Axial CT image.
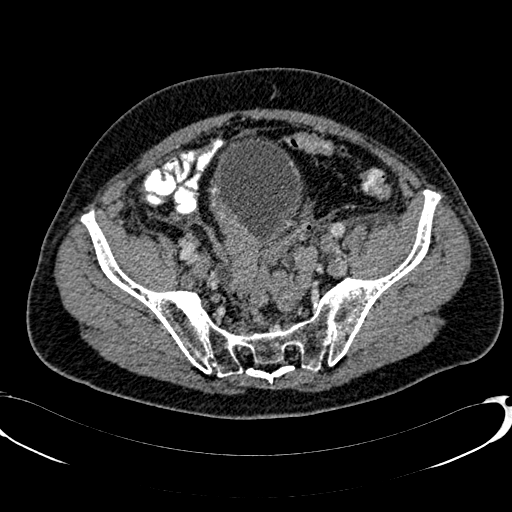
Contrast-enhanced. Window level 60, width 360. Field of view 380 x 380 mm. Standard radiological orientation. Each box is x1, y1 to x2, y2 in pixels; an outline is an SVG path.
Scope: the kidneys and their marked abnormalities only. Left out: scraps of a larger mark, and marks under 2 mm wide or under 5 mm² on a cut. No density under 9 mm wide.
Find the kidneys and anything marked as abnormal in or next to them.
The slice lies below the level of the kidneys, by about 10 cm; no kidney tissue is cut.